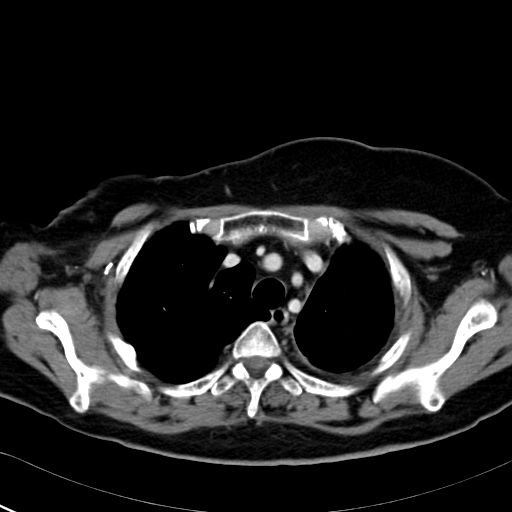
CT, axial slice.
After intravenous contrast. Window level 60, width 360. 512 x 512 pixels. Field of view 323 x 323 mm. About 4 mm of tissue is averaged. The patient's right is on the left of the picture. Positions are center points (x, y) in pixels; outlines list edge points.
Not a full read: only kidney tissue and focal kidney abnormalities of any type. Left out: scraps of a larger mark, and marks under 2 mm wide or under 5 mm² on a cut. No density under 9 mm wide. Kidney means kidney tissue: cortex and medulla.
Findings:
No kidney is on this slice, which lies roughly 22 cm above the level of the kidneys.